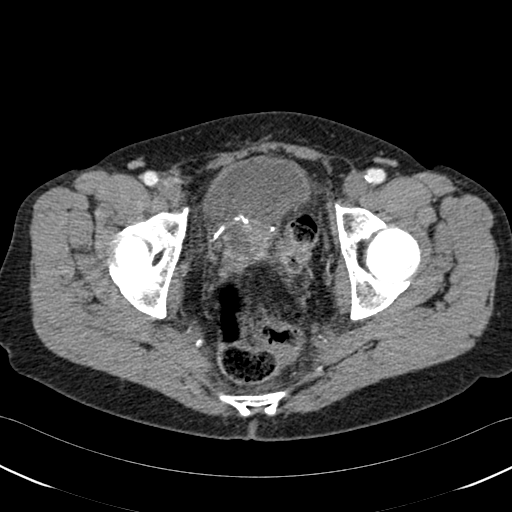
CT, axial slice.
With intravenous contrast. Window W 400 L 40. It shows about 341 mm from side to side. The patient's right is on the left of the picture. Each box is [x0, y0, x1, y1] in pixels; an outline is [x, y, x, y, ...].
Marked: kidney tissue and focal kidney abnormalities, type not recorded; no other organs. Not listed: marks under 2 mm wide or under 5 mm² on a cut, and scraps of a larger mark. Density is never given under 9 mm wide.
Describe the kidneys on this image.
No kidney is on this slice, which lies about 17 cm below the level of the kidneys.